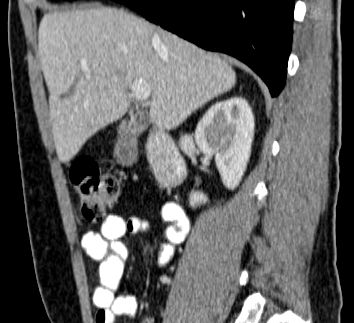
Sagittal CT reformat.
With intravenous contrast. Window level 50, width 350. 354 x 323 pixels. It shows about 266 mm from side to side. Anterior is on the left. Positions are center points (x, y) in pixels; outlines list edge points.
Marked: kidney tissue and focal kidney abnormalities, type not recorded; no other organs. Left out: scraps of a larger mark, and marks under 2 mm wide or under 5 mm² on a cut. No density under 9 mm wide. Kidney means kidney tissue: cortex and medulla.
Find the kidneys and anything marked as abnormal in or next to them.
Right kidney tissue: in two parts, outline (194, 193) (204, 194) (207, 198) (207, 203) (202, 205) (191, 205) (189, 196) and outline (230, 98) (245, 98) (250, 106) (253, 120) (255, 122) (255, 136) (251, 143) (250, 161) (245, 174) (240, 179) (236, 187) (233, 189) (225, 185) (221, 177) (220, 171) (216, 165) (215, 157) (204, 156) (195, 140) (195, 130) (210, 106) (217, 102) (224, 102).
The right kidney shows no marked focal lesion here.